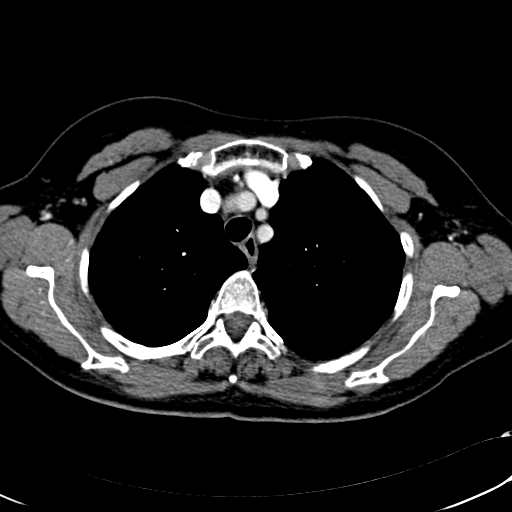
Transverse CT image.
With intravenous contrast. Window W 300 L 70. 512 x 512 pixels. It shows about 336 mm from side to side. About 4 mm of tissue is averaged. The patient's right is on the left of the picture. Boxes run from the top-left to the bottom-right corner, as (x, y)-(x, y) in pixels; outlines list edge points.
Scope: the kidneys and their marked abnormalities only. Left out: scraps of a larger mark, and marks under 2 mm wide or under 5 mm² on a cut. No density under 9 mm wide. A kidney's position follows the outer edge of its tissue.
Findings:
This slice is about 21 cm above the level of the kidneys and shows no kidney.